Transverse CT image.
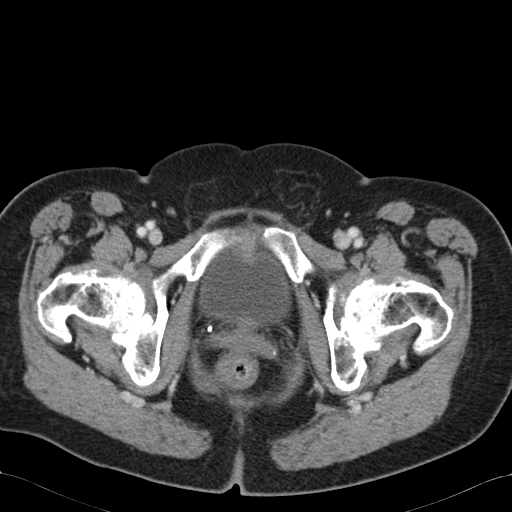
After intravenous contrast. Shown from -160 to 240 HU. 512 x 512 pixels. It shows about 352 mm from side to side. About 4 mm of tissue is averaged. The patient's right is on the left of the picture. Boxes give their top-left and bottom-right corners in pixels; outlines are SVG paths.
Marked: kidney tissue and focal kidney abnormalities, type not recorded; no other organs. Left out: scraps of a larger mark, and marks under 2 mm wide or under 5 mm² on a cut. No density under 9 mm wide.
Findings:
The slice lies below the level of the kidney, by roughly 18 cm; no kidney tissue is cut.